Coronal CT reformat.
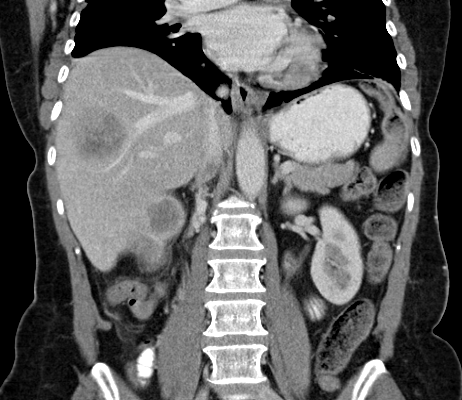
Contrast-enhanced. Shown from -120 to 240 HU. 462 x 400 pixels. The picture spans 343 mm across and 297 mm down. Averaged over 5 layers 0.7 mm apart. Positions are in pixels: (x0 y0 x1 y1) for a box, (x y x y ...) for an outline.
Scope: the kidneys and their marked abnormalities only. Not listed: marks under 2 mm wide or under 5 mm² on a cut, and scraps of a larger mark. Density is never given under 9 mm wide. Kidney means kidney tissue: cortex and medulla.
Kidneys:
The right kidney is not seen on this cut. Left kidney tissue: in two parts, outline (291 198 296 198 299 200 304 201 307 205 307 208 302 212 286 213 283 209 283 206 286 201) and outline (326 206 337 209 344 216 355 230 360 244 360 253 363 263 363 274 360 287 355 296 347 304 343 306 336 306 328 302 321 295 313 281 311 273 312 261 317 249 317 241 322 235 320 210).
No focal abnormality is marked in the left kidney on this image.